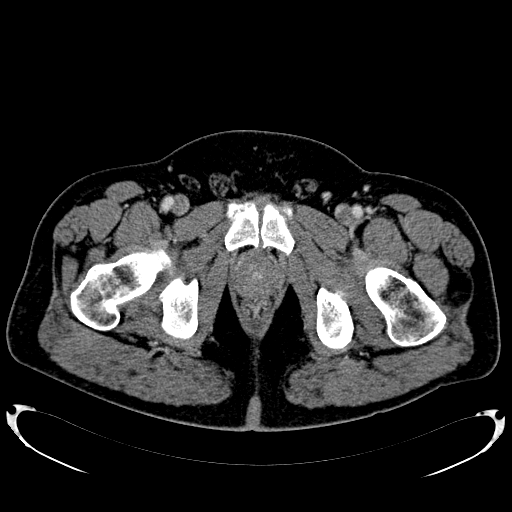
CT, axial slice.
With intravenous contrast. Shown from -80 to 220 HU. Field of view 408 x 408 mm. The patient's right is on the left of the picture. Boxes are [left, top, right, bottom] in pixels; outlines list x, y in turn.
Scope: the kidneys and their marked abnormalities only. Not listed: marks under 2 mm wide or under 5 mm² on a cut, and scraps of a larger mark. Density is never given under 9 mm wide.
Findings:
No kidney is on this slice, which lies roughly 17 cm below the level of the kidneys.